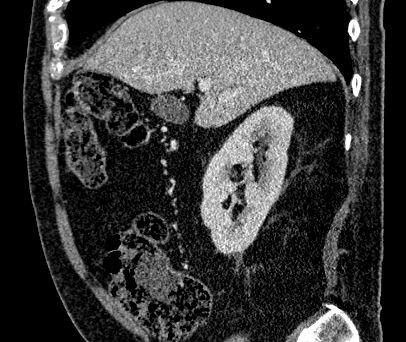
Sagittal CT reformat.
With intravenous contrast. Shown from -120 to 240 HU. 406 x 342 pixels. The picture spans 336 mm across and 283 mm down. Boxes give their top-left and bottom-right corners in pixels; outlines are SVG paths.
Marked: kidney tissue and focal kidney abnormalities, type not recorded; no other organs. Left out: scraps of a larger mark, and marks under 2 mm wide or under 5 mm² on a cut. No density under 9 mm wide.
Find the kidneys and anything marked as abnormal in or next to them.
The right renal parenchyma is at x1=200 y1=105 x2=295 y2=255.
No focal abnormality is marked in the right kidney on this image.